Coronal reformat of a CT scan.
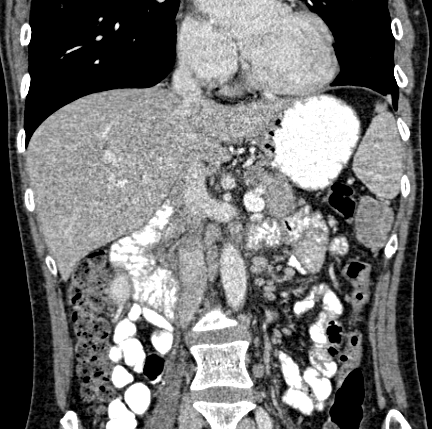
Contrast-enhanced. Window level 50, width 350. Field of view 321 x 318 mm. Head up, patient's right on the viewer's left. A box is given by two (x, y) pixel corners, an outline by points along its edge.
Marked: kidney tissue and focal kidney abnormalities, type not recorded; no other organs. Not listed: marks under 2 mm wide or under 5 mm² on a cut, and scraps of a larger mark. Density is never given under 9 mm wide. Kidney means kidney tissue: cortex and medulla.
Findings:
Right kidney tissue: (108, 272)-(131, 303). No left kidney on this image.
No lesion is recorded in the right kidney on this cut.